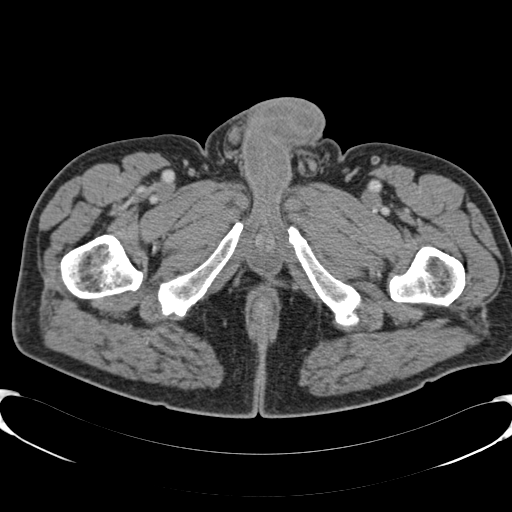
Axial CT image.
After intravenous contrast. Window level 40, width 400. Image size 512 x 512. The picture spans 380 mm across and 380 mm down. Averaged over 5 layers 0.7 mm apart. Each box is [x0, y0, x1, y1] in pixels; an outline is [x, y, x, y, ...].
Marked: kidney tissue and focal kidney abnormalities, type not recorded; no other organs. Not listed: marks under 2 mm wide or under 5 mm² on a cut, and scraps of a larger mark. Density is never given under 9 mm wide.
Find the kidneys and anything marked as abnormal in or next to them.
No kidney is on this slice, which lies roughly 23 cm below the level of the kidneys.